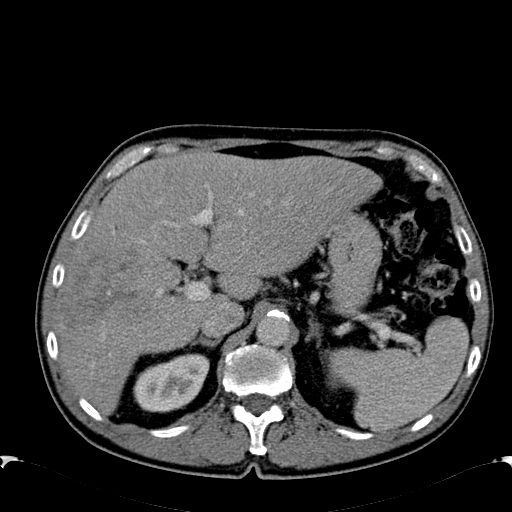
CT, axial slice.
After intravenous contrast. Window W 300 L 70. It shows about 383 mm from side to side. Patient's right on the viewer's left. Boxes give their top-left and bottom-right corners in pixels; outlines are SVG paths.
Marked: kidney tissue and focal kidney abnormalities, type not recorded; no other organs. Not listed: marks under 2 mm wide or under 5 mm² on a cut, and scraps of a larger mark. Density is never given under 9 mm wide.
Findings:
Right kidney x1=134 y1=353 x2=211 y2=414, cut through its upper pole. The left renal parenchyma is at x1=326 y1=375 x2=338 y2=390.
No focal lesion is recorded in either kidney on this cut.